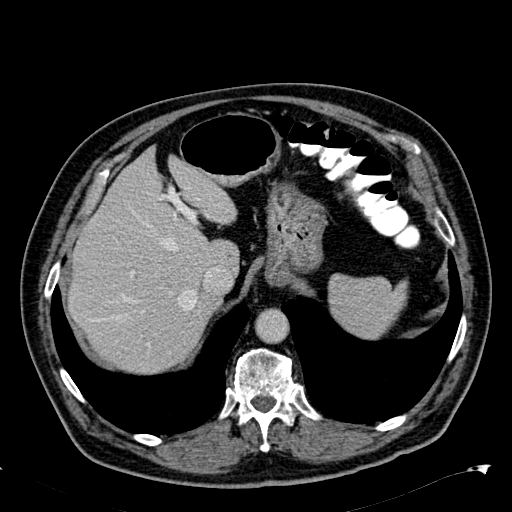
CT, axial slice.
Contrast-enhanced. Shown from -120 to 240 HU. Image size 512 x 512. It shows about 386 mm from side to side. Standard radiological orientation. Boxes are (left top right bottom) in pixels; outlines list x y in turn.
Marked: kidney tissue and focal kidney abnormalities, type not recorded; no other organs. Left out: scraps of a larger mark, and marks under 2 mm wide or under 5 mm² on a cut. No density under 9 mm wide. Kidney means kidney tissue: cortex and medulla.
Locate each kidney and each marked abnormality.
The slice lies above the level of the kidney, by roughly 5 cm; no kidney tissue is cut.